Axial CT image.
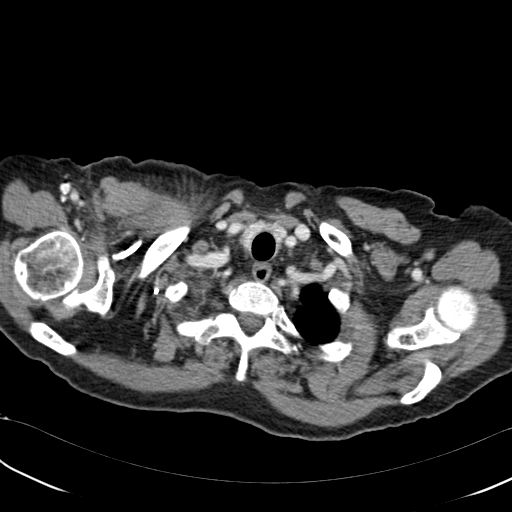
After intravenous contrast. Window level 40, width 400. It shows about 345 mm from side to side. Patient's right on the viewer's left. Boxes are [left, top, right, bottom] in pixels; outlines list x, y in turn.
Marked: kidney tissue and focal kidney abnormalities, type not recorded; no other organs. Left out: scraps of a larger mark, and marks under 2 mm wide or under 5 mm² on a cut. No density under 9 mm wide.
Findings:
This slice is roughly 24 cm above the level of the kidney and shows no kidney.